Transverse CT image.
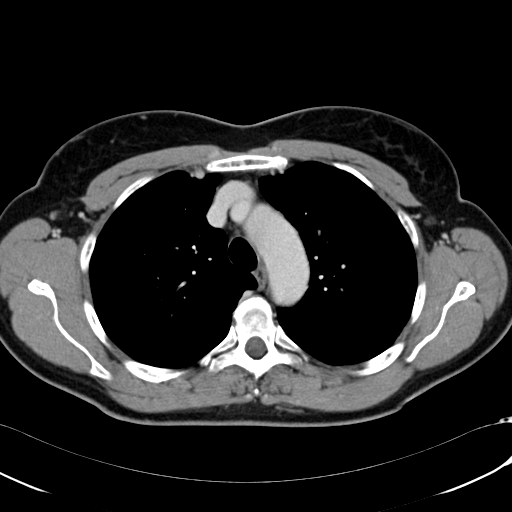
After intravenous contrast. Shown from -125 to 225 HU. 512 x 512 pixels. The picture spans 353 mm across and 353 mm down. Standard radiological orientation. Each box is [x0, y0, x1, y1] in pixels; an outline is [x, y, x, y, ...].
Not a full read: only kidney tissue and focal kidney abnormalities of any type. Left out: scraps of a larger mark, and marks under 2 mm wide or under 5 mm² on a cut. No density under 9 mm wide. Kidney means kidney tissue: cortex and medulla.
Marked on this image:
No kidney is on this slice, which lies about 19 cm above the level of the kidneys.